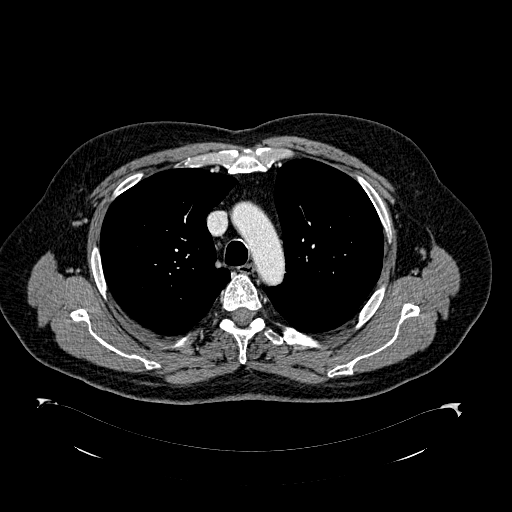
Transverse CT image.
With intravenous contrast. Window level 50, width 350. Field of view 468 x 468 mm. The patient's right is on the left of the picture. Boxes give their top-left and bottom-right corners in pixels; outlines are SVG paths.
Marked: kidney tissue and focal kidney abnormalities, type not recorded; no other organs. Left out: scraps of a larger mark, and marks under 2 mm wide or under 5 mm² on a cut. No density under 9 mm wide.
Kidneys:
The slice lies above the level of the kidneys, by about 19 cm; no kidney tissue is cut.